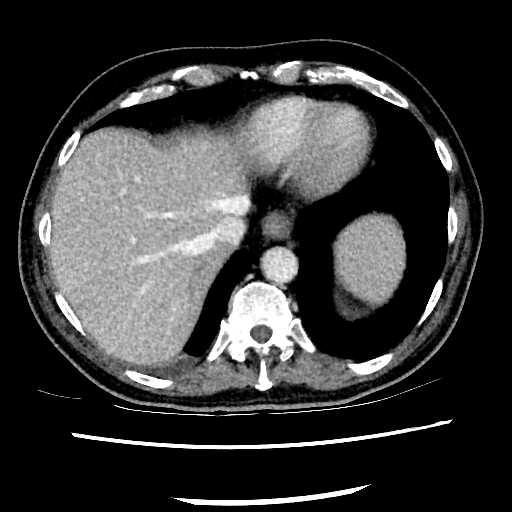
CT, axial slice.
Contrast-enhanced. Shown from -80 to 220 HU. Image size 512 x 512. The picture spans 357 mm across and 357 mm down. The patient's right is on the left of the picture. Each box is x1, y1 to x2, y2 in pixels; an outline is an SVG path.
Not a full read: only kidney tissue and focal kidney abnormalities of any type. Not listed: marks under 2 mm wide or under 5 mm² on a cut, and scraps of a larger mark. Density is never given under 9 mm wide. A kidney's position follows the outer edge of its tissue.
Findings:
The slice lies above the level of the kidneys, by roughly 4 cm; no kidney tissue is cut.